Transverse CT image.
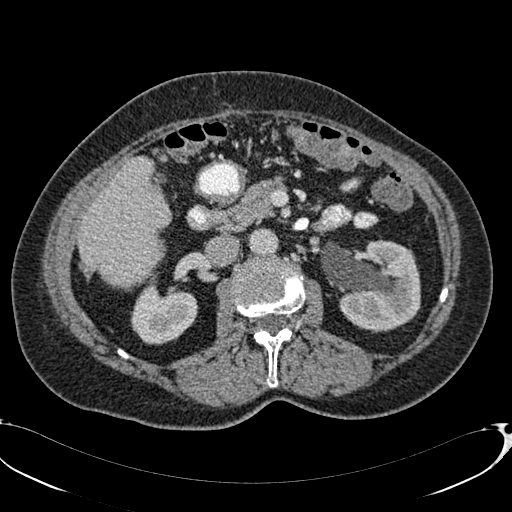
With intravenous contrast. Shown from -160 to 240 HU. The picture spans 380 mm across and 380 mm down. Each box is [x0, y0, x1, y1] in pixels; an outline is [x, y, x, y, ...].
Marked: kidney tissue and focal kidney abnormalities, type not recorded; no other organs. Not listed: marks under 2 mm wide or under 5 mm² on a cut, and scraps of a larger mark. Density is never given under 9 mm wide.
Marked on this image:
Right kidney tissue: outline [152, 285, 157, 290, 160, 298, 165, 298, 177, 293, 190, 294, 195, 298, 198, 308, 197, 315, 186, 331, 184, 331, 179, 337, 174, 340, 160, 344, 145, 343, 138, 332, 134, 330, 132, 327, 132, 318, 136, 302, 146, 288]. Left kidney tissue: outline [377, 241, 391, 241, 410, 252, 417, 265, 421, 293, 420, 308, 413, 318, 400, 327, 385, 332, 372, 332, 364, 328, 360, 328, 350, 322, 342, 314, 340, 310, 341, 301, 345, 298, 354, 295, 366, 295, 374, 292, 384, 292, 391, 296, 395, 292, 396, 290, 392, 271, 385, 263, 376, 260, 371, 260, 370, 252, 368, 257, 368, 247, 369, 248, 372, 244, 370, 242]; the slice crosses its interpolar region.
No lesion is recorded in either kidney on this cut.